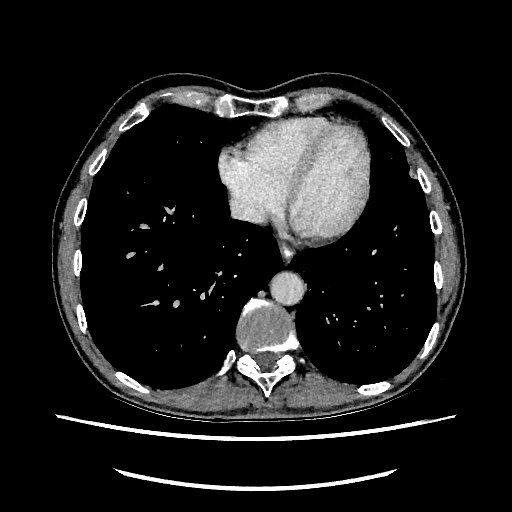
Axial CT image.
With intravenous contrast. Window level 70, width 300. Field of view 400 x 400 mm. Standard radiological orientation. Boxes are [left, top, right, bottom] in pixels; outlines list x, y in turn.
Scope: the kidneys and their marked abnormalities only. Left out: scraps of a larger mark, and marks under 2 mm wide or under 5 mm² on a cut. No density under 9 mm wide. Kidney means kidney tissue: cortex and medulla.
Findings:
The slice lies above the level of the kidneys, by roughly 5 cm; no kidney tissue is cut.